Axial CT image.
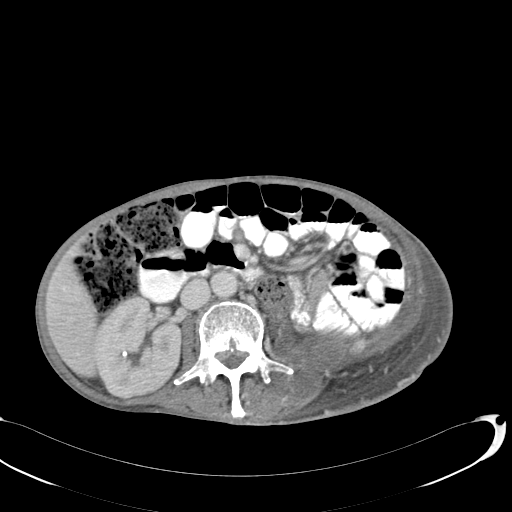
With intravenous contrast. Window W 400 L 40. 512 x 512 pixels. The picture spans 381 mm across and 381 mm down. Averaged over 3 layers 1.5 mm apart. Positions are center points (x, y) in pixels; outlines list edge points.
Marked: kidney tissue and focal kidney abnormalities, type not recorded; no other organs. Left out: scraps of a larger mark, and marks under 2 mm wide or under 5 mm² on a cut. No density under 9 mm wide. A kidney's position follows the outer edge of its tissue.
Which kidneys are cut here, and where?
Right kidney tissue: outline (135, 297) (145, 299) (148, 302) (150, 308) (150, 313) (145, 320) (142, 329) (142, 330) (144, 331) (144, 341) (138, 349) (138, 352) (129, 353) (125, 351) (122, 354) (122, 357) (128, 361) (131, 361) (132, 366) (139, 367) (140, 360) (145, 355) (145, 351) (147, 348) (153, 347) (152, 333) (159, 327) (167, 324) (173, 324) (177, 326) (181, 332) (180, 354) (176, 369) (170, 378) (161, 387) (155, 391) (149, 392) (144, 395) (122, 398) (114, 395) (107, 389) (106, 384) (100, 375) (95, 358) (94, 339) (104, 321) (122, 304), cut through its middle third. The left renal fossa holds no kidney.
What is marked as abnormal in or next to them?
No focal lesion is recorded in the right kidney on this cut.